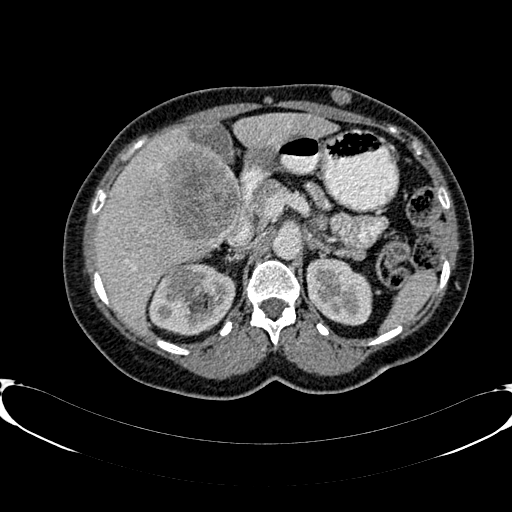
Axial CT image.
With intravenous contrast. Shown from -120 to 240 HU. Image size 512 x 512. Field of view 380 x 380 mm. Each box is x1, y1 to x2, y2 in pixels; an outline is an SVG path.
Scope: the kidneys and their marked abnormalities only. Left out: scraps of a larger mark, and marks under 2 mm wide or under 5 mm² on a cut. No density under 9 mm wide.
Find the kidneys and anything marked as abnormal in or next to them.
Right kidney tissue: outline M192 265L208 266L218 274L227 276L233 282L234 296L225 317L215 327L209 330H204L198 334L181 335L156 325L151 317V305L157 288L161 281L171 271V288L177 292L186 295H189L192 293L198 285L199 280L202 277L199 273L191 271L186 267Z. Left kidney x1=304 y1=257 x2=374 y2=327, at the level of its upper third.
The right kidney has an abnormality of 2.5 x 2.2 cm, anterior part, outline M178 267H186L188 269L195 272H198L202 275L199 281L198 286L194 292L190 295L179 293L171 289L170 276L172 270Z; about 60 HU inside, hypodense to the adjacent parenchyma (100 HU).
No focal abnormality is marked in the left kidney on this image.